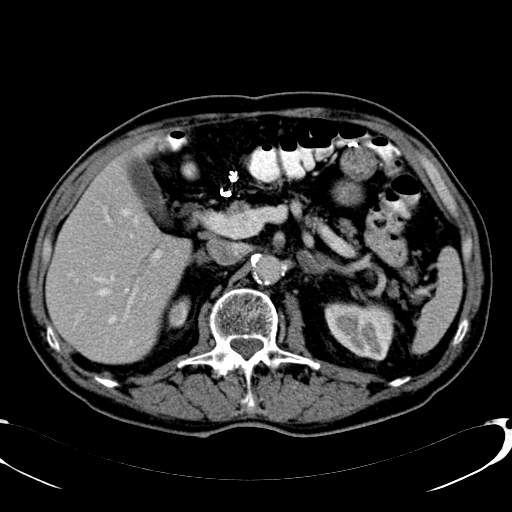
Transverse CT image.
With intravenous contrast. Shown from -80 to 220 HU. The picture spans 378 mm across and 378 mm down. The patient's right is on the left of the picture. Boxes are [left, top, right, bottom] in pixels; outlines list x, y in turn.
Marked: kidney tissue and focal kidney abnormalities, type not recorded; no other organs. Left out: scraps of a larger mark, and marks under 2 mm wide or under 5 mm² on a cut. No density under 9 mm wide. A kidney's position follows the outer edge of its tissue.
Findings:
Right kidney tissue: [167, 295, 192, 328]; the slice crosses its upper third. The left renal parenchyma is at [323, 300, 396, 362], at the level of its upper third.
No abnormality is recorded in either kidney on this cut.